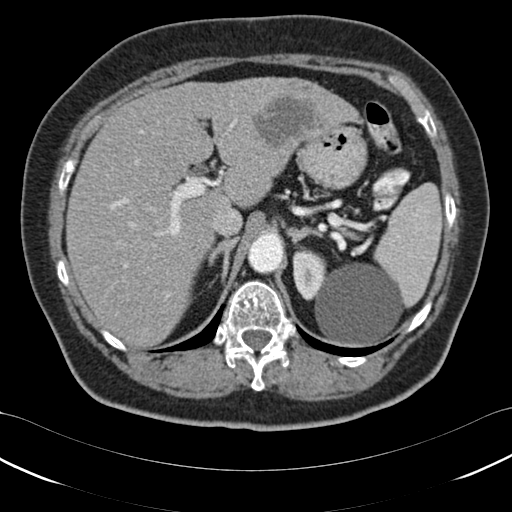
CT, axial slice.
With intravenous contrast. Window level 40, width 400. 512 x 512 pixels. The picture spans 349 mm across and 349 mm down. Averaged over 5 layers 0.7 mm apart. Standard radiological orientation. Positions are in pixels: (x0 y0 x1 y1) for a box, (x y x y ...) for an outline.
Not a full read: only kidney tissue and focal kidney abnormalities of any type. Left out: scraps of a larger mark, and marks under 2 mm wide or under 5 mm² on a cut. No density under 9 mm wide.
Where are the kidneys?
The right kidney is not seen on this cut. Left kidney tissue: outline (301 252 312 253 319 258 323 264 324 273 326 275 329 275 327 282 322 287 315 303 311 299 305 298 301 294 294 280 293 257).
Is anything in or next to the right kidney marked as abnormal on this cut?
No.
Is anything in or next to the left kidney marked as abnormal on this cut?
Yes. 60 mm abnormality of the left kidney, outline (350 265 371 265 377 267 384 272 397 286 400 303 403 308 402 315 394 327 383 338 378 341 364 344 340 343 325 337 318 325 316 319 315 302 322 286 334 272 342 267); about 10 HU inside, near water density.